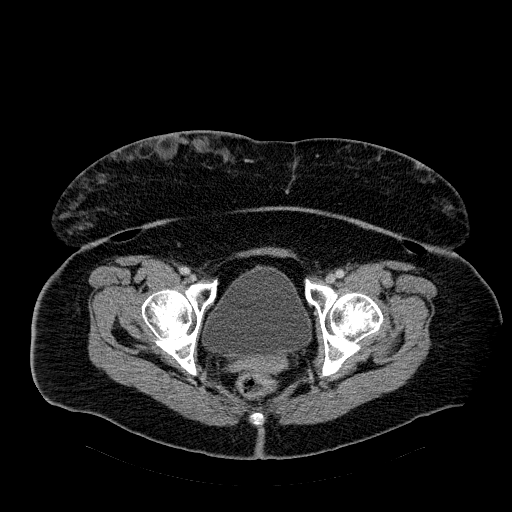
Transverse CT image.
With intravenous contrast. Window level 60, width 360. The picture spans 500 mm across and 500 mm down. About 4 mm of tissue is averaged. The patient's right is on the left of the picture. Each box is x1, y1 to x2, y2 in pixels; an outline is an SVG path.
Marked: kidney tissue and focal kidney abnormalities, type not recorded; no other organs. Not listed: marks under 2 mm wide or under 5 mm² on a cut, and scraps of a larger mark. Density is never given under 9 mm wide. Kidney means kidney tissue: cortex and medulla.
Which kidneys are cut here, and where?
No kidney is on this slice, which lies roughly 21 cm below the level of the kidneys.
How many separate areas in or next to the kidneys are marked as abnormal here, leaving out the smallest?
None.